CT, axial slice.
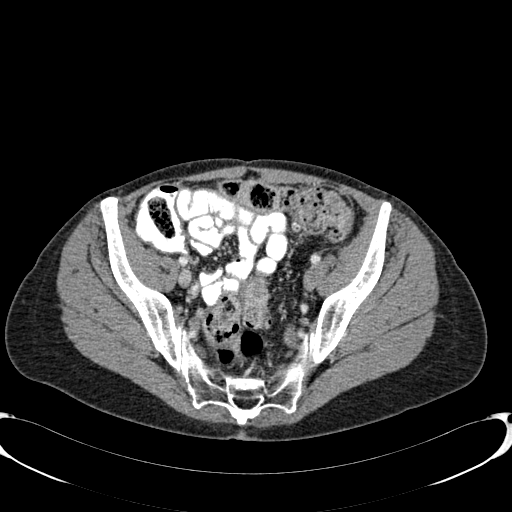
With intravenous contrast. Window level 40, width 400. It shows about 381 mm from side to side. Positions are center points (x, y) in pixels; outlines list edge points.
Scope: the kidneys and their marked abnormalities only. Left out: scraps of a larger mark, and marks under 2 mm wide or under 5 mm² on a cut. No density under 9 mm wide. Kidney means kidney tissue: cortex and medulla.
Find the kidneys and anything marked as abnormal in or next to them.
No kidney is on this slice, which lies roughly 12 cm below the level of the kidneys.